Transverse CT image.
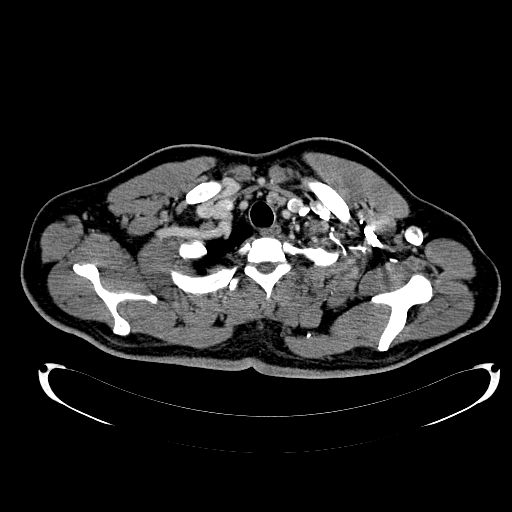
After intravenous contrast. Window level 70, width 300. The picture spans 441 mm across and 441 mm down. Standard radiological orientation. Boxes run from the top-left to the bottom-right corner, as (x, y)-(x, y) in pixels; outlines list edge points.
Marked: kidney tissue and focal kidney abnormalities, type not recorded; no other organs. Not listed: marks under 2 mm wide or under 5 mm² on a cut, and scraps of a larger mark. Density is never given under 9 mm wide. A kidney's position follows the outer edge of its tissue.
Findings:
The slice lies above the level of the kidneys, by roughly 24 cm; no kidney tissue is cut.